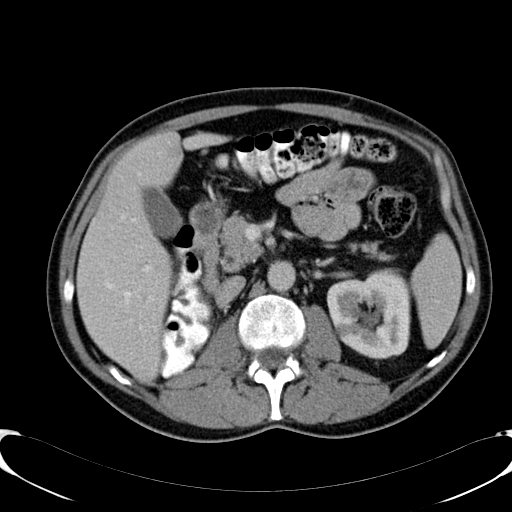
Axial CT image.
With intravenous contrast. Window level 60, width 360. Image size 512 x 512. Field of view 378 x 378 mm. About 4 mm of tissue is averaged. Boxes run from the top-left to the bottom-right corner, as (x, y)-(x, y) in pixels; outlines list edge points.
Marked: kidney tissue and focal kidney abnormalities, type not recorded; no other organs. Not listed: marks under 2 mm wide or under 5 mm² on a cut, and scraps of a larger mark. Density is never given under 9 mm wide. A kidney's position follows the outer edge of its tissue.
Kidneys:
The right kidney is absent. Left kidney tissue: outline (382, 270) (397, 272) (404, 278) (406, 285) (408, 286) (409, 293) (410, 322) (408, 347) (405, 351) (401, 355) (394, 355) (390, 358) (379, 359) (371, 358) (370, 356) (360, 354) (355, 349) (349, 347) (342, 340) (340, 340) (341, 335) (348, 332) (351, 328) (346, 325) (341, 325) (336, 328) (333, 324) (332, 318) (330, 317) (327, 295) (330, 287) (333, 284) (344, 282) (345, 280) (360, 280) (361, 282) (363, 282) (372, 272).
The left kidney has an abnormality of 12 x 8 mm, posteromedial part, at (335, 324)-(352, 339).